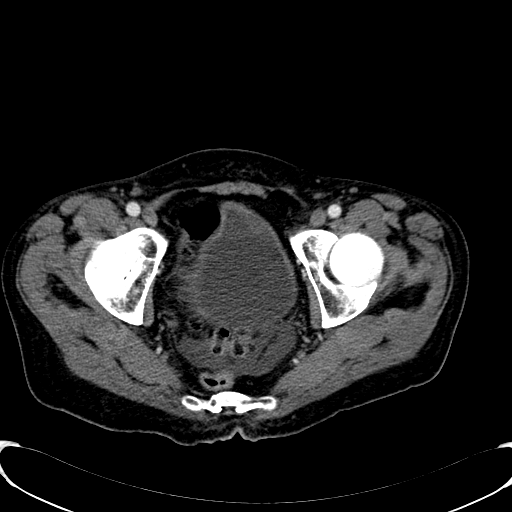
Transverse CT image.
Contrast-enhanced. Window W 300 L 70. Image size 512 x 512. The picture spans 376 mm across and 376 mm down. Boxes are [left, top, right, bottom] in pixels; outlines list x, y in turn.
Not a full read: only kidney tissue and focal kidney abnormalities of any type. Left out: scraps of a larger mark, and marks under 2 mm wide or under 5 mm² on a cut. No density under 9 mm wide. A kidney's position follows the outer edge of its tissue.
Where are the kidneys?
The slice lies below the level of the kidneys, by about 15 cm; no kidney tissue is cut.
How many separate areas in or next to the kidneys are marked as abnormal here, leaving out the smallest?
None.